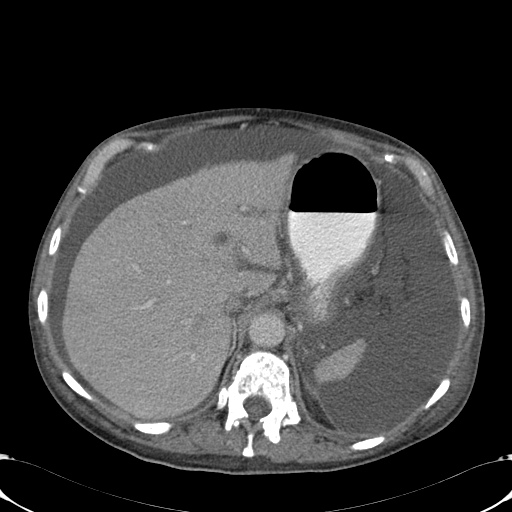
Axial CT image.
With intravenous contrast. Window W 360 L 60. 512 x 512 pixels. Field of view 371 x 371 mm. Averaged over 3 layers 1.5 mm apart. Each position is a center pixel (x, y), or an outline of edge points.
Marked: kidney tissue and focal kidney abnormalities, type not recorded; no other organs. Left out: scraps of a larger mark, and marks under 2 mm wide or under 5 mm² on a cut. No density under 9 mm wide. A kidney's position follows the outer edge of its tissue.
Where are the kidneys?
This slice is roughly 4 cm above the level of the kidneys and shows no kidney.
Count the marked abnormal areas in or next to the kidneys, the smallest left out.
None.